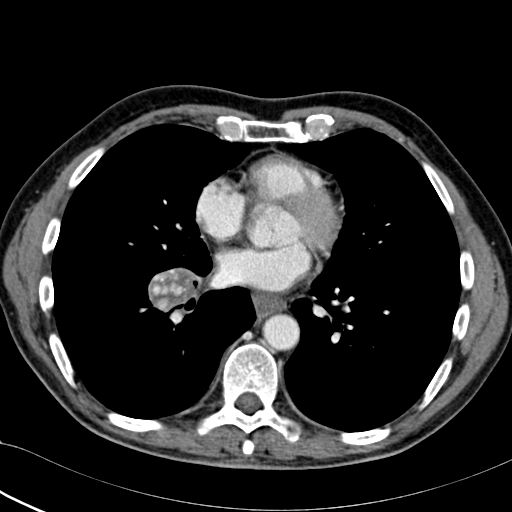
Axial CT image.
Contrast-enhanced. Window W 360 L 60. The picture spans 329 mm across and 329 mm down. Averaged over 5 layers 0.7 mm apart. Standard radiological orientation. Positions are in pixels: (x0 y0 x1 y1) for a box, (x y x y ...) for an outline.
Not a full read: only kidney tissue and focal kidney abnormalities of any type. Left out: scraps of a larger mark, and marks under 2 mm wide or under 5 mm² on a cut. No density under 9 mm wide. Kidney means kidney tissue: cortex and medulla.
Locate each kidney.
No kidney is on this slice, which lies roughly 10 cm above the level of the kidney.
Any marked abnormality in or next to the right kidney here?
No.
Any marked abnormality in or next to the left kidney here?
No.